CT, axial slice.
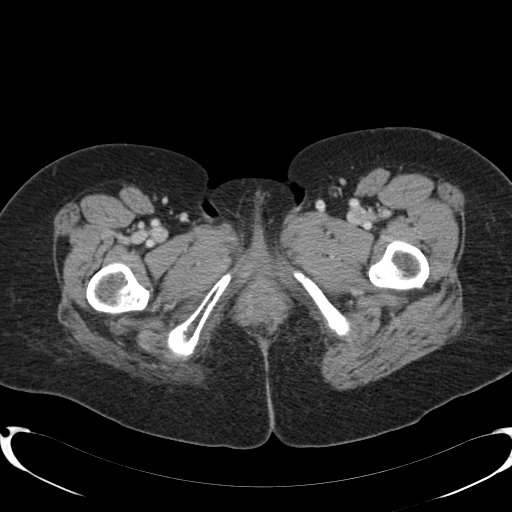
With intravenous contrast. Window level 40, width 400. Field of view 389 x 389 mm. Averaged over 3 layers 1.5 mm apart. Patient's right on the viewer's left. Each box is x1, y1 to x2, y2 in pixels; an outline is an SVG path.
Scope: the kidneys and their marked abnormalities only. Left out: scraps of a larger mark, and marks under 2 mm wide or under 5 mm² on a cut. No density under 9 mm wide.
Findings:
The slice lies below the level of the kidneys, by roughly 24 cm; no kidney tissue is cut.